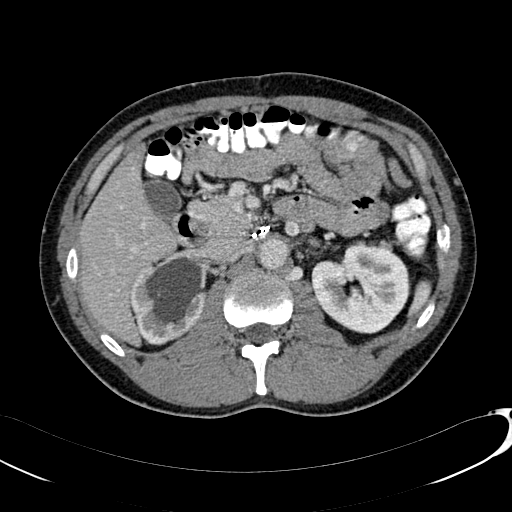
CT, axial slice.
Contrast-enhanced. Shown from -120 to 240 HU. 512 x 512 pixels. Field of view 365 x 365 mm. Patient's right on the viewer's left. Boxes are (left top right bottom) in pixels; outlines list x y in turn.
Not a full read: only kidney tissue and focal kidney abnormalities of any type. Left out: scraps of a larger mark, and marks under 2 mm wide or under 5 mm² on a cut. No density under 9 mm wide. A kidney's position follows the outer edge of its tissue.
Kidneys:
Right kidney (129 262 207 346). Left kidney (310 242 412 334).
No focal abnormality is marked in either kidney on this image.